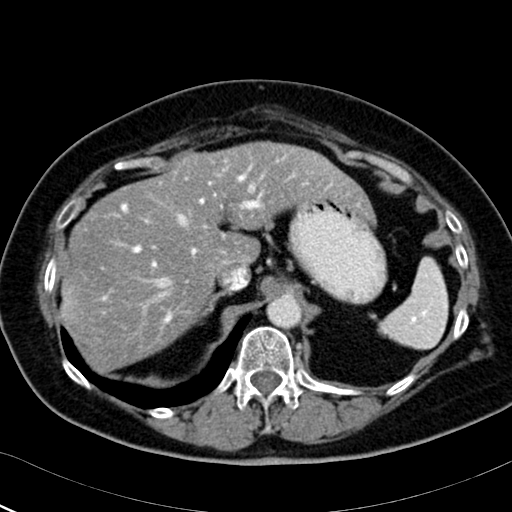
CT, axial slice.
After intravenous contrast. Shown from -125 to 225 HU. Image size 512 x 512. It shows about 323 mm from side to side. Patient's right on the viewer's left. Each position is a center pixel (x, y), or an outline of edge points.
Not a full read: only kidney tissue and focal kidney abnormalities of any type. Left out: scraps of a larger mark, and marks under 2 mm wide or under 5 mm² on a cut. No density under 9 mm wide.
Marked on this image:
The slice lies above the level of the kidneys, by less than 3 cm; no kidney tissue is cut.